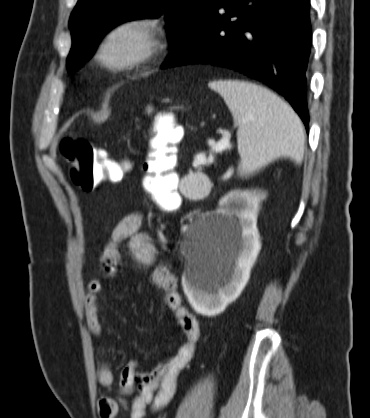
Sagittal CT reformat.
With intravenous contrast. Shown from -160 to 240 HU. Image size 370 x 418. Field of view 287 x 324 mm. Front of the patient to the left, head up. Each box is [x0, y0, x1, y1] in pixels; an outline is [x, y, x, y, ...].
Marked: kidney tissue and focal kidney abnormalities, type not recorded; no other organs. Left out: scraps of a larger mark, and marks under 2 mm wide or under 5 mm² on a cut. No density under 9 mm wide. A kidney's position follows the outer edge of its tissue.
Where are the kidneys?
The left renal parenchyma is at [180, 188, 266, 319].
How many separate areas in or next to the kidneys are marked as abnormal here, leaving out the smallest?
None.
The left kidney shows no marked lesion here.